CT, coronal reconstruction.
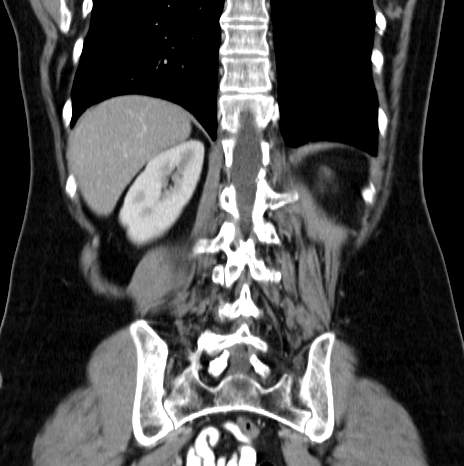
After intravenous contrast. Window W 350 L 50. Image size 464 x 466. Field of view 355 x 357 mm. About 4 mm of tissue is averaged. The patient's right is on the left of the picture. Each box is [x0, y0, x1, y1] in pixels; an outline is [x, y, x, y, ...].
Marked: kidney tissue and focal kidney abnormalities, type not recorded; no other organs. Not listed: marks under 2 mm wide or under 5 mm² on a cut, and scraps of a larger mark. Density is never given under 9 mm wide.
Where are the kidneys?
Right kidney tissue: [118, 137, 206, 245]. No left kidney on this image.
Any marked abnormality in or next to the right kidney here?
No. No focal lesion is recorded in the right kidney on this cut.
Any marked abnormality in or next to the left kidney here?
No.